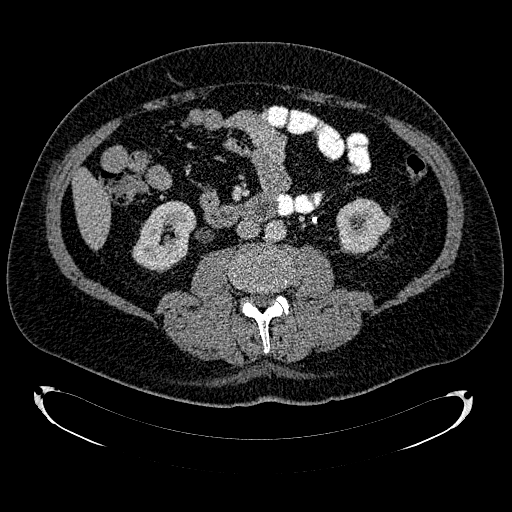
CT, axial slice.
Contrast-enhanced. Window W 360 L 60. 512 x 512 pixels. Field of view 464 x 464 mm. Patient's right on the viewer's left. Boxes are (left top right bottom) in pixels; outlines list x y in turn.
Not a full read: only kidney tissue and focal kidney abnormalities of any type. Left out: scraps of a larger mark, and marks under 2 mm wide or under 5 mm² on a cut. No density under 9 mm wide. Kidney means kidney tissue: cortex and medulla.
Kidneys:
The right renal parenchyma is at (131 199 198 273), cut through its lower third. Left kidney (335 196 392 254).
No focal abnormality is marked in either kidney on this image.